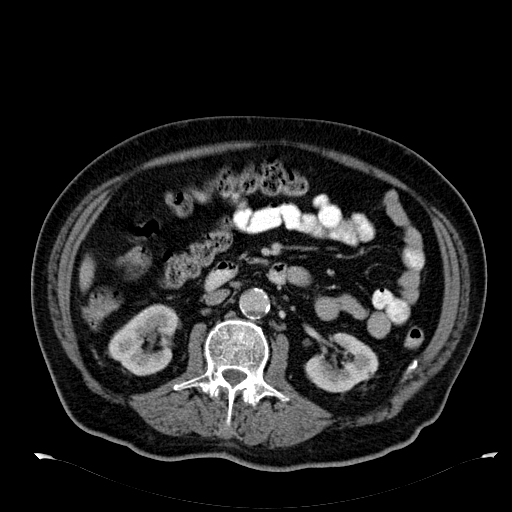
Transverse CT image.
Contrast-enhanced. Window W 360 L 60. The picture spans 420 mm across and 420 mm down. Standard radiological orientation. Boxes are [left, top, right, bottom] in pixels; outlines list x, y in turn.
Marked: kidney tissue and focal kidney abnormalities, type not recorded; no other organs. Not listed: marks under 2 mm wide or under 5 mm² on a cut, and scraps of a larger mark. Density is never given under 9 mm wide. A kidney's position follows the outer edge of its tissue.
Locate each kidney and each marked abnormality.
Right kidney tissue: outline [155, 305, 166, 306, 171, 308, 176, 313, 177, 328, 174, 331, 173, 335, 163, 335, 157, 328, 152, 330, 144, 337, 141, 348, 146, 352, 156, 352, 161, 350, 163, 347, 169, 347, 172, 351, 172, 358, 167, 366, 163, 368, 161, 371, 140, 375, 130, 372, 123, 366, 120, 361, 116, 360, 112, 356, 110, 351, 110, 343, 113, 336, 124, 325, 126, 325, 135, 316, 137, 316, 146, 308]. Left kidney tissue: outline [336, 333, 345, 333, 354, 336, 362, 343, 367, 345, 378, 358, 377, 371, 375, 373, 370, 371, 368, 372, 367, 380, 364, 380, 363, 382, 357, 384, 354, 388, 345, 391, 344, 393, 338, 393, 337, 391, 335, 393, 334, 391, 328, 391, 319, 388, 316, 384, 312, 382, 312, 380, 308, 377, 306, 372, 306, 363, 312, 357, 317, 355, 322, 355, 325, 362, 328, 363, 331, 367, 339, 369, 343, 368, 346, 362, 349, 362, 354, 359, 354, 357, 349, 352, 347, 352, 343, 347, 330, 340].
Abnormality of the left kidney, lateral part, 6 x 6 mm, at [366, 370, 375, 379].
No abnormality is recorded in the right kidney on this cut.